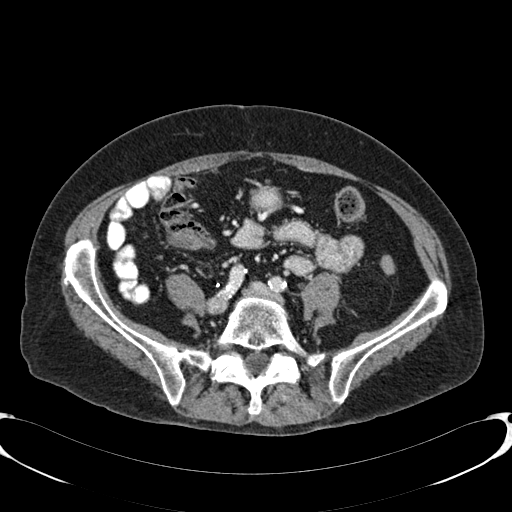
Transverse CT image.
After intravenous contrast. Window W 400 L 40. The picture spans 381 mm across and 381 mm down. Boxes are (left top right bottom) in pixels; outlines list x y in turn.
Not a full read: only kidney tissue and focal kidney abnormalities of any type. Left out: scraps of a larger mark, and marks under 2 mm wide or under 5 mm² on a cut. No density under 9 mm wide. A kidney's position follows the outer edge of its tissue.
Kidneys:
This slice is less than 3 cm below the level of the kidney and shows no kidney.